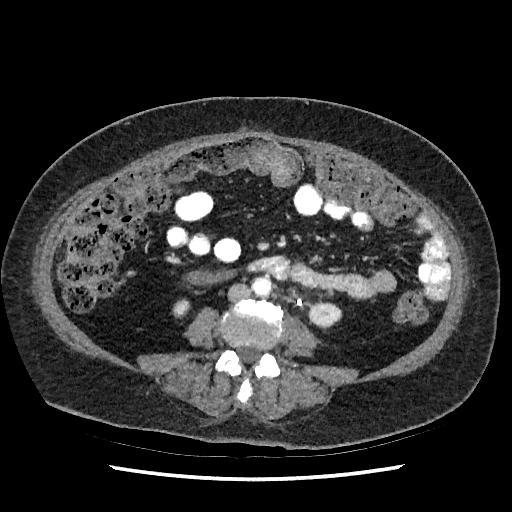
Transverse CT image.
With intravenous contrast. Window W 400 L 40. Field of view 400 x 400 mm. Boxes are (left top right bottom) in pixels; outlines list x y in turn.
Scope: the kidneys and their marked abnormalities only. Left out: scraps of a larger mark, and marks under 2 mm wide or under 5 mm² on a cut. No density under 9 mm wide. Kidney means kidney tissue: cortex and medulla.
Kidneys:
The right renal parenchyma is at (171 296 193 319); the slice crosses its lower pole. Left kidney tissue: (306 300 344 330), at the level of its lower pole.
No focal abnormality is marked in either kidney on this image.